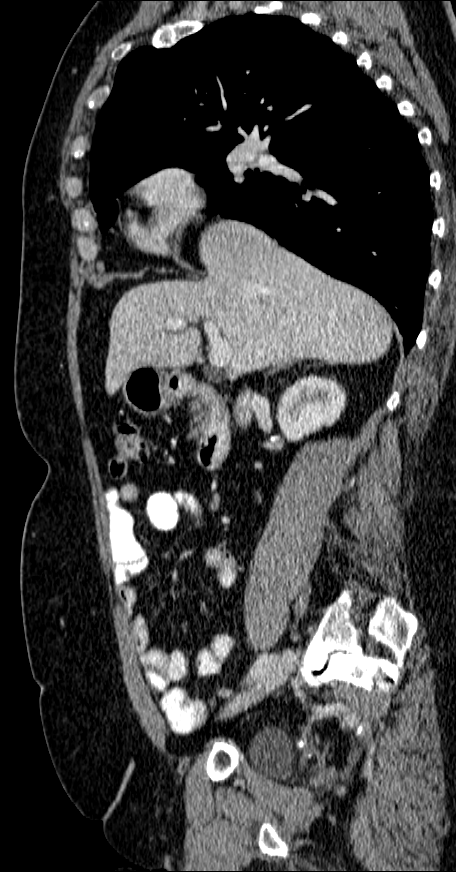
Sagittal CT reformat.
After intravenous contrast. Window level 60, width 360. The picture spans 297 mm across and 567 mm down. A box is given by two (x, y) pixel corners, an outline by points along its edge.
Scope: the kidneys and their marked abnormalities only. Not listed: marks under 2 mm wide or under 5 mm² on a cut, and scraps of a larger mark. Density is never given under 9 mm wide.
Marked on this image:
Right kidney (275, 372)-(347, 443).
No focal lesion is recorded in the right kidney on this cut.